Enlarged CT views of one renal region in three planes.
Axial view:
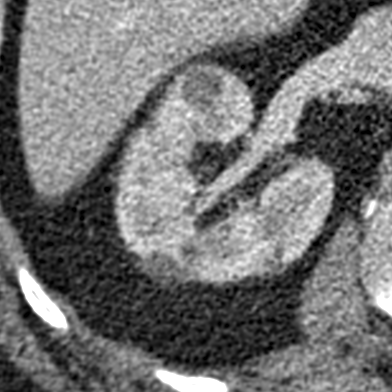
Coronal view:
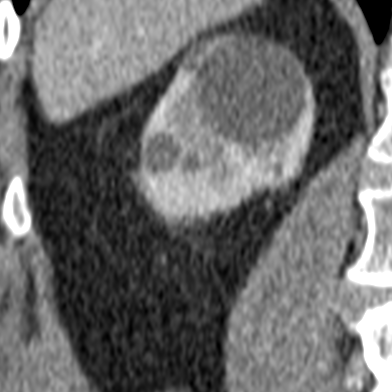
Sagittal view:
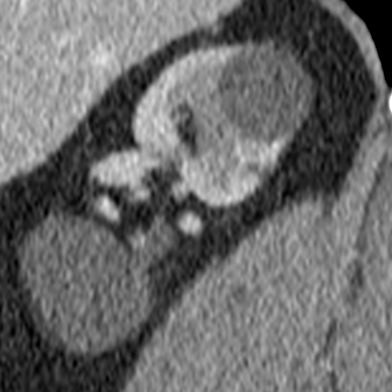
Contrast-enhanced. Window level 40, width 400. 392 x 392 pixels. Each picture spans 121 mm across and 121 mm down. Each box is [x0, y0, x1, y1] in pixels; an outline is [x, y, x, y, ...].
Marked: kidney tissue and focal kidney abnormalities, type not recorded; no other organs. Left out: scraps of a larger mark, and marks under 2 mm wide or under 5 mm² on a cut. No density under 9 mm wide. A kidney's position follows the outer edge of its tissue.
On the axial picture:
Right kidney tissue: outline [224, 73, 230, 73, 240, 78, 249, 87, 249, 94, 254, 102, 254, 108, 251, 112, 251, 119, 239, 136, 233, 139, 217, 137, 216, 141, 200, 147, 193, 156, 191, 168, 196, 177, 196, 188, 188, 204, 188, 208, 196, 224, 202, 227, 209, 223, 216, 223, 232, 213, 255, 207, 285, 172, 288, 172, 298, 162, 305, 159, 317, 160, 330, 173, 333, 181, 333, 199, 317, 235, 310, 242, 309, 246, 293, 261, 289, 263, 282, 262, 287, 254, 287, 248, 282, 244, 278, 246, 272, 252, 269, 260, 265, 262, 266, 271, 256, 276, 248, 276, 243, 279, 230, 279, 228, 281, 183, 279, 183, 268, 171, 253, 166, 251, 152, 253, 145, 264, 141, 264, 130, 248, 122, 232, 122, 224, 117, 217, 117, 198, 120, 194, 120, 167, 122, 165, 122, 158, 127, 153, 135, 135, 143, 127, 149, 129, 158, 129, 160, 127, 158, 117, 154, 113, 155, 107, 163, 99, 165, 92, 177, 80, 182, 82, 180, 90, 183, 97, 192, 106, 197, 106, 200, 109, 209, 109, 223, 92, 226, 83, 223, 77], cut through its middle third.
Abnormality of the right kidney, posterolateral part, 1.2 x 0.9 cm, at [143, 249, 185, 283]; mean about 20 HU, near water density.
0.5 x 0.5 cm abnormality of the right kidney, anterolateral part, at [143, 112, 162, 131].
Abnormality of the right kidney, 0.6 x 0.6 cm, at [178, 239, 202, 263].
1.4 x 1.3 cm abnormality of the right kidney, anterior part, at [178, 66, 228, 111]; average density 30 HU, hypodense to the adjacent parenchyma (110 HU).
Abnormality of the right kidney, posteromedial part, 1.0 x 0.6 cm, at [263, 242, 289, 276].
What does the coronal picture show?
Right kidney tissue: outline [180, 64, 185, 65, 193, 95, 201, 106, 201, 120, 214, 130, 215, 136, 242, 148, 250, 157, 265, 157, 273, 152, 275, 144, 281, 138, 287, 137, 297, 129, 298, 119, 306, 99, 311, 99, 310, 138, 296, 175, 278, 187, 259, 189, 237, 207, 221, 215, 212, 216, 206, 220, 199, 218, 191, 221, 168, 219, 157, 208, 148, 191, 140, 184, 137, 175, 139, 165, 147, 167, 157, 174, 172, 171, 178, 163, 182, 163, 186, 173, 189, 176, 194, 176, 197, 173, 198, 160, 196, 158, 189, 158, 182, 161, 180, 159, 182, 148, 169, 133, 154, 134, 142, 144, 139, 141, 152, 123, 160, 102, 177, 75].
Abnormality of the right kidney, lateral middle third, 1.4 x 1.3 cm, at [138, 131, 185, 176].
Abnormality of the right kidney, 0.6 x 0.5 cm, at [179, 155, 201, 179].
The right kidney has an abnormality of 4.3 x 3.5 cm, medial upper third, outline [218, 36, 241, 36, 246, 40, 266, 40, 275, 45, 283, 45, 299, 61, 305, 84, 306, 102, 299, 117, 297, 131, 281, 139, 275, 145, 276, 151, 267, 157, 246, 156, 240, 148, 215, 137, 214, 131, 200, 119, 200, 106, 193, 97, 183, 63, 182, 50, 184, 46, 192, 41, 212, 41].
Right renal abnormality, at [268, 162, 286, 179]; smaller than 5 mm in this plane.
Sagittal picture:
Right kidney tissue: outline [225, 49, 231, 49, 233, 54, 222, 64, 216, 76, 214, 88, 216, 100, 222, 105, 225, 115, 235, 120, 230, 130, 239, 137, 254, 141, 278, 142, 282, 139, 289, 140, 284, 152, 272, 165, 268, 167, 259, 167, 255, 163, 248, 165, 248, 170, 259, 179, 258, 186, 254, 191, 250, 192, 235, 205, 209, 206, 186, 190, 180, 172, 180, 154, 188, 151, 197, 141, 193, 118, 190, 115, 187, 115, 184, 118, 177, 151, 167, 156, 152, 152, 142, 146, 134, 132, 134, 124, 139, 105, 146, 92, 157, 76, 176, 60, 183, 55, 197, 55, 205, 50].
The right kidney has an abnormality of 4.4 x 3.6 cm, lower third, outline [59, 219, 80, 219, 110, 232, 130, 253, 144, 294, 143, 308, 132, 333, 128, 337, 119, 339, 112, 347, 96, 355, 78, 356, 57, 346, 46, 331, 40, 309, 30, 297, 25, 287, 18, 252, 33, 230]; separate from the kidney tissue on this cut, joined to it elsewhere.
Abnormality of the right kidney, posterior upper third, 3.3 x 2.9 cm, at [212, 43, 315, 145].
0.8 x 0.4 cm abnormality of the right kidney, posterior part, at [245, 160, 274, 179].
The abnormality at [263, 242, 289, 276] (axial), [268, 162, 286, 179] (coronal) and [245, 160, 274, 179] (sagittal) is one and the same: right kidney, posteromedial part, at the junction of the middle third and upper third, 7 mm wide, 9 mm deep and 5 mm tall on these cuts.